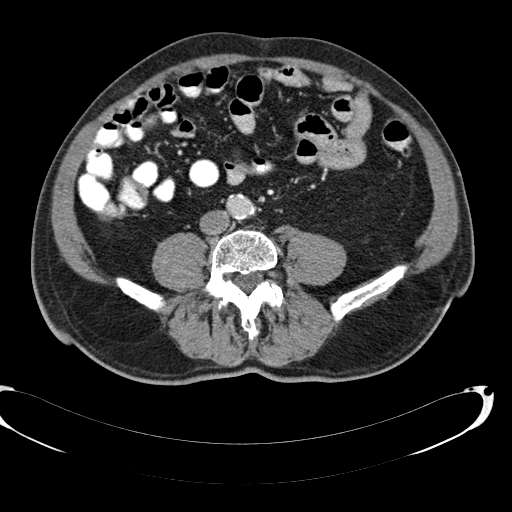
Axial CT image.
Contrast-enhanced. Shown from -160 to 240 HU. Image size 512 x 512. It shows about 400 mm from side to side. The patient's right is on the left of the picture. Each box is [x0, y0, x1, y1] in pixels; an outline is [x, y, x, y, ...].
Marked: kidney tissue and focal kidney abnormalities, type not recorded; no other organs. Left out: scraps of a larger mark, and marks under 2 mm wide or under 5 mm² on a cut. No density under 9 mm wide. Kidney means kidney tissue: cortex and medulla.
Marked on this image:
This slice is less than 3 cm below the level of the kidney and shows no kidney.